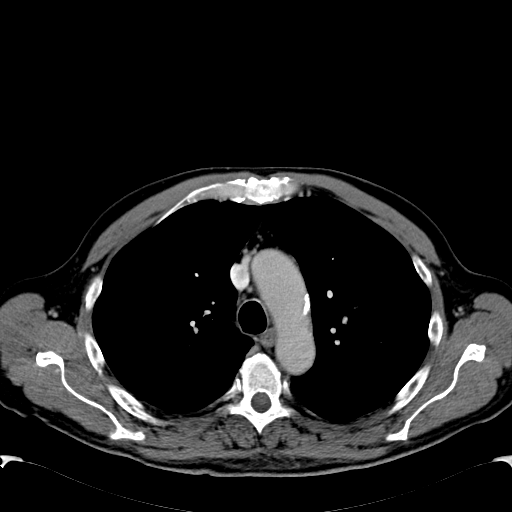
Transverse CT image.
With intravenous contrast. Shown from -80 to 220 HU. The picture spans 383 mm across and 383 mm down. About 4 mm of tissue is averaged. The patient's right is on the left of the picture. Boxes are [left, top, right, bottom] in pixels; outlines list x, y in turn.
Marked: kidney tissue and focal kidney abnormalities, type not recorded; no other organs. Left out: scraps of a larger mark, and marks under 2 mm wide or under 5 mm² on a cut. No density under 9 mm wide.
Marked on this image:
No kidney is on this slice, which lies roughly 18 cm above the level of the kidneys.